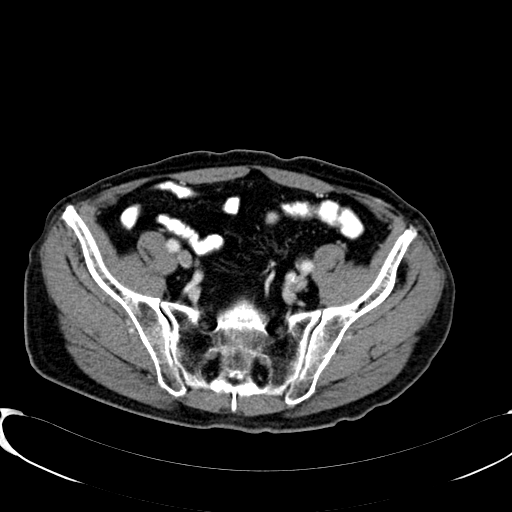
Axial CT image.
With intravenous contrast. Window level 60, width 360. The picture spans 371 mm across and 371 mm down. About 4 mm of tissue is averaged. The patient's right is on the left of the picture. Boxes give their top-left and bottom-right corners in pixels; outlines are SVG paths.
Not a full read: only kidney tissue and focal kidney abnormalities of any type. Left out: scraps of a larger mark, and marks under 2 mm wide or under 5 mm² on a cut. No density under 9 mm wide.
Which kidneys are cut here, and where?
The slice lies below the level of the kidneys, by roughly 11 cm; no kidney tissue is cut.
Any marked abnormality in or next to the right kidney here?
No.
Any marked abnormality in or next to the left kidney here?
No.